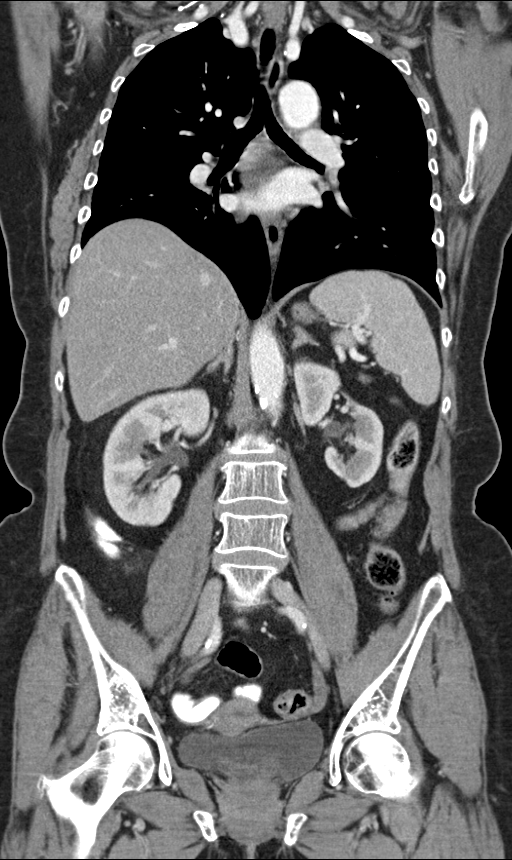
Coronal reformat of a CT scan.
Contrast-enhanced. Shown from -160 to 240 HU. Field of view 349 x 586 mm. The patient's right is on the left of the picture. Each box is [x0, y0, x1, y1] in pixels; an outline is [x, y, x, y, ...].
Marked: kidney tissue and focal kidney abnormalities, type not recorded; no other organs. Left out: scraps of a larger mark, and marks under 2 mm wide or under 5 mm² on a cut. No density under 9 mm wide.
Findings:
Right kidney tissue: [101, 387, 212, 529]. Left kidney tissue: in two parts, outline [300, 364, 313, 364, 332, 370, 336, 373, 339, 379, 340, 386, 333, 395, 330, 408, 327, 414, 322, 421, 315, 426, 307, 426, 299, 420, 298, 417, 298, 396, 295, 388, 294, 370] and outline [350, 403, 361, 404, 370, 408, 377, 415, 383, 429, 383, 449, 381, 462, 377, 472, 371, 480, 357, 489, 352, 489, 349, 487, 342, 479, 333, 472, 326, 462, 326, 449, 330, 446, 333, 446, 337, 450, 345, 462, 350, 461, 355, 455, 355, 449, 352, 444, 352, 437, 355, 432, 355, 419, 352, 415, 349, 405].
No focal abnormality is marked in either kidney on this image.